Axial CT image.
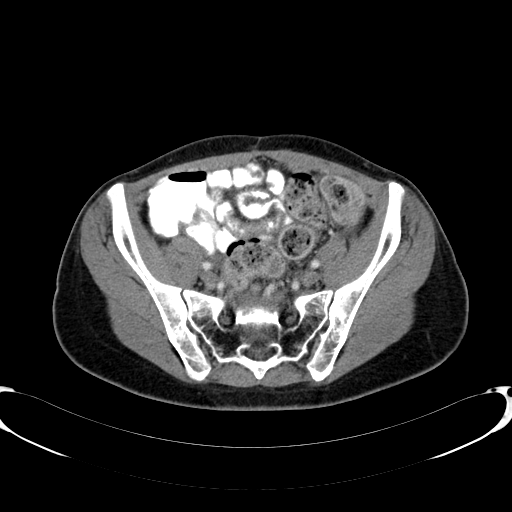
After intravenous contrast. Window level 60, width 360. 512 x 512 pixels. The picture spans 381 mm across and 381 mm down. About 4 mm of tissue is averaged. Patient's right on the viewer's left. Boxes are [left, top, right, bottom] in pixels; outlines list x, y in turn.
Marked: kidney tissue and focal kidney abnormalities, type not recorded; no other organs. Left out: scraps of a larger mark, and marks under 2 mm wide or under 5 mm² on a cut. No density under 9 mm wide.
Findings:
The slice lies below the level of the kidneys, by roughly 7 cm; no kidney tissue is cut.